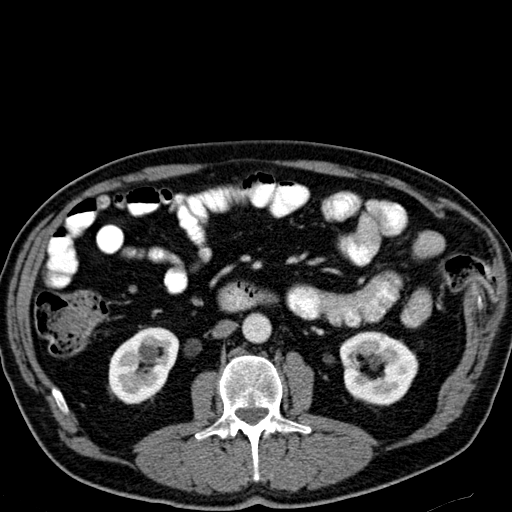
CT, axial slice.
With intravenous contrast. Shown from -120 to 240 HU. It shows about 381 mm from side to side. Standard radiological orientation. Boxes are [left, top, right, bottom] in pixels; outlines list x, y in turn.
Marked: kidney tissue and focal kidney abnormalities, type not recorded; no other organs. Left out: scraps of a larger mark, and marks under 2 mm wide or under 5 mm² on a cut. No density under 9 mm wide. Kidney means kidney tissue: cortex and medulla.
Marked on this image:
Right kidney tissue: [107, 326, 181, 406]; the slice crosses its lower pole. Left kidney [338, 329, 420, 406], at the level of its lower pole.
Left renal focal abnormality, at [378, 334, 387, 342]; under 5 mm on this cut.
No focal abnormality is marked in the right kidney on this image.